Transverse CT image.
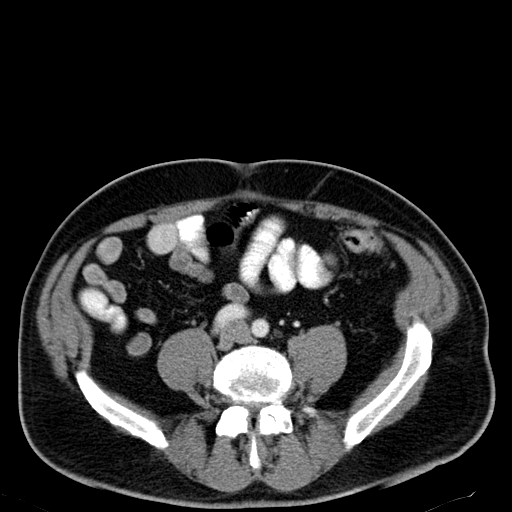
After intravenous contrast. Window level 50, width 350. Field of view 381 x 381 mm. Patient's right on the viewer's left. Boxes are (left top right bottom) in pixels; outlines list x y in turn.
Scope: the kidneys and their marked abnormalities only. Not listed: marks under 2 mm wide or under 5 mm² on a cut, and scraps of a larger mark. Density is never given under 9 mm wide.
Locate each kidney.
No kidney is on this slice, which lies roughly 6 cm below the level of the kidneys.
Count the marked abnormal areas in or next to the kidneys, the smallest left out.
None.